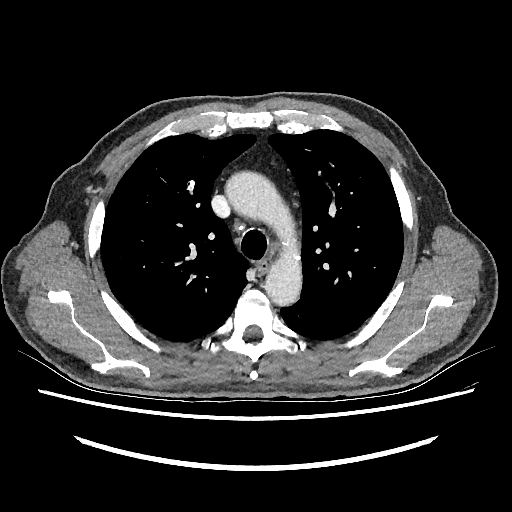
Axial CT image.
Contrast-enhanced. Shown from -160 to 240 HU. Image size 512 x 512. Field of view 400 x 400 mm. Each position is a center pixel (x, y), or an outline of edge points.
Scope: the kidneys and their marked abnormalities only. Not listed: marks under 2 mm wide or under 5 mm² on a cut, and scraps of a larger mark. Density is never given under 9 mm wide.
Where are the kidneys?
The slice lies above the level of the kidneys, by about 16 cm; no kidney tissue is cut.
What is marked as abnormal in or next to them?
None.